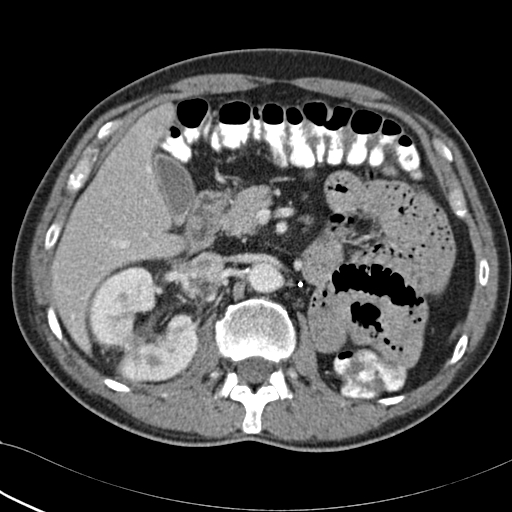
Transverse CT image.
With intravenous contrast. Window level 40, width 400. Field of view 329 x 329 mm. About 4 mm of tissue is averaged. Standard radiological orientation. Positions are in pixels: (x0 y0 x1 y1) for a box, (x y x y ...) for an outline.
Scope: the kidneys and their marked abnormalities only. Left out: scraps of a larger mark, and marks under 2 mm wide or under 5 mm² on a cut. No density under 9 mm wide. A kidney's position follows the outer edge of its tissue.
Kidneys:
Right kidney tissue: outline (128 269 147 270 153 278 153 283 156 291 156 306 153 309 147 309 140 312 132 324 133 339 135 341 138 341 140 343 157 343 161 339 167 339 170 341 171 340 174 337 170 333 172 329 166 329 166 326 170 320 176 319 180 315 185 315 190 318 195 325 195 353 193 356 191 356 190 361 187 364 185 364 182 369 170 378 163 379 160 380 162 382 131 382 122 377 120 374 120 367 125 356 124 347 119 344 102 344 98 342 91 330 91 306 96 290 98 287 107 282 114 274); the slice crosses its middle third. The left kidney is absent.
- Lesion of the right kidney, at (165 332 175 342); seen only at its margin on this cut.